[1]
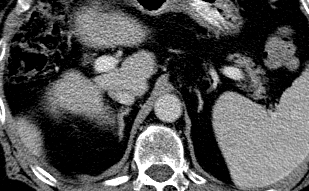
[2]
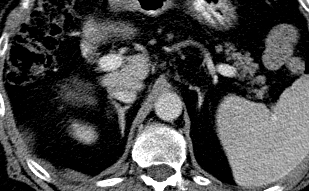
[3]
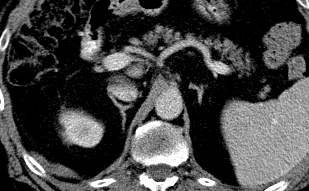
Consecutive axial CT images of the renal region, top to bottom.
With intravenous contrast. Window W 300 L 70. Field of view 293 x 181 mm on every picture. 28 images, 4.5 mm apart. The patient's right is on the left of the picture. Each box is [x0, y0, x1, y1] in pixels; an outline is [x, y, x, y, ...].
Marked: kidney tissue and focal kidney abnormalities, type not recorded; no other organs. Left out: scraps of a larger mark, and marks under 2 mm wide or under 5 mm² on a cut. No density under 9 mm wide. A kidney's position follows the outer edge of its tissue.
Right kidney: first seen on image 2. Images 1 to 3: no lesion recorded.
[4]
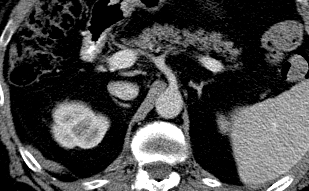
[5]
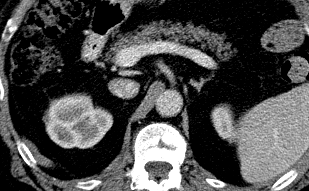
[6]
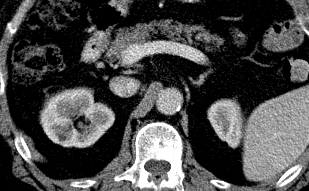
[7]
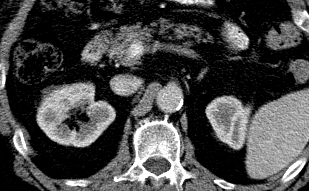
The left kidney comes into view on image 4. On image 4, right kidney [51, 101, 112, 151] and left kidney [215, 113, 229, 135]. The right kidney has a lesion of 9 x 8 mm, posterolateral upper pole, seen from image 5 to 6; on image 6 it is at [56, 132, 67, 143].
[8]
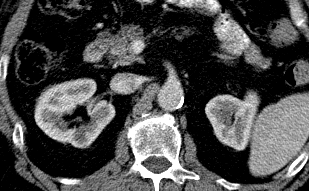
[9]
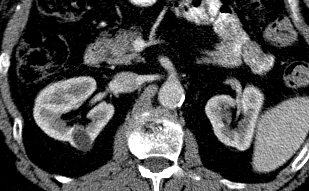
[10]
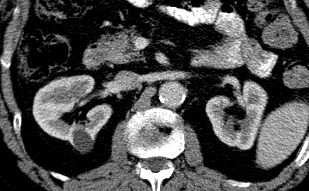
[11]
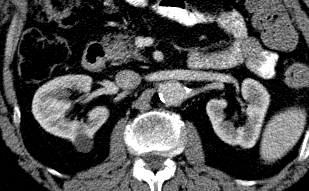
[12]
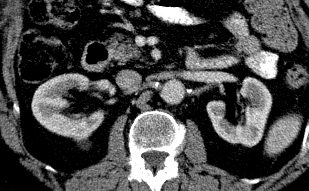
Image 11: right kidney outline [65, 75, 86, 75, 92, 78, 90, 91, 84, 92, 72, 89, 69, 90, 69, 93, 62, 99, 66, 107, 64, 107, 61, 110, 61, 111, 66, 119, 70, 121, 83, 121, 85, 123, 88, 113, 95, 108, 105, 107, 109, 110, 109, 116, 107, 117, 104, 124, 95, 133, 93, 138, 85, 133, 81, 132, 76, 135, 74, 139, 74, 144, 68, 139, 60, 138, 59, 136, 50, 133, 43, 128, 36, 120, 32, 110, 33, 99, 37, 90, 49, 81, 52, 81, 57, 77] and left kidney [204, 76, 272, 150]. The right kidney has a lesion of 28 x 19 mm, posterior part, at the junction of the interpolar region and upper pole, on images 8 to 12, widest on image 10 at [70, 125, 95, 155]; attenuation near 10 HU, darker than the nearby kidney tissue (about 110 HU).
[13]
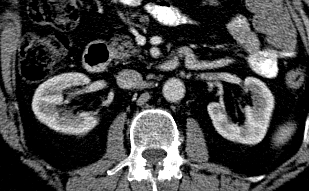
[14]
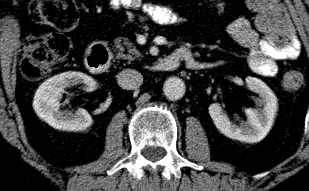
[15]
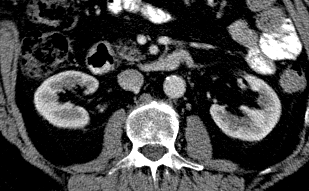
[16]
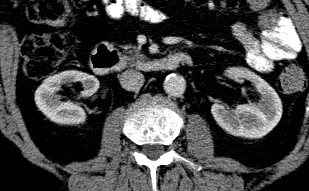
On image 13, right kidney [30, 71, 101, 138] and left kidney [206, 75, 276, 147].
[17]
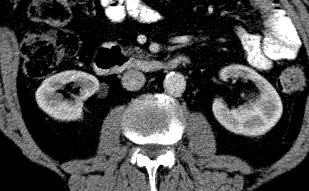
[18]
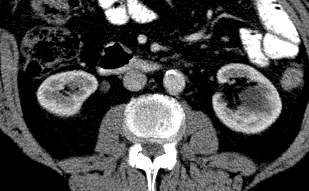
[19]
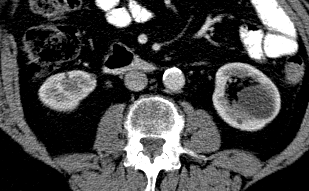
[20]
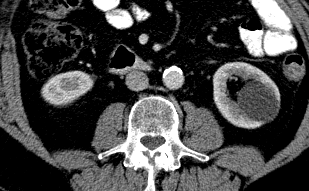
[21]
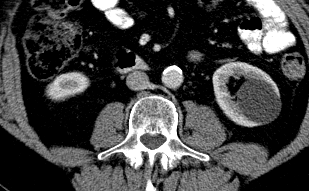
Image 20: right kidney [40, 68, 96, 108] and left kidney outline [231, 62, 248, 63, 262, 70, 271, 78, 280, 91, 281, 103, 278, 102, 278, 98, 275, 92, 268, 84, 257, 82, 250, 83, 245, 78, 239, 76, 232, 77, 227, 84, 227, 91, 231, 101, 238, 103, 242, 111, 253, 121, 259, 123, 265, 122, 266, 125, 255, 129, 238, 127, 230, 123, 218, 110, 214, 101, 214, 74, 219, 67]. Lesion of the right kidney, anterior lower pole, 6 x 3 mm, on image 19 at [63, 71, 69, 79]. Lesion of the left kidney, posterior interpolar region, 8 x 6 mm, on images 18 to 19, widest on image 19 at [235, 116, 244, 126]. Lesion of the right kidney, medial lower pole, 7 x 6 mm, on images 19 to 20, widest on image 19 at [89, 72, 98, 80]. A further lesion on the left goes on past image 21.
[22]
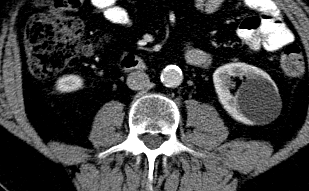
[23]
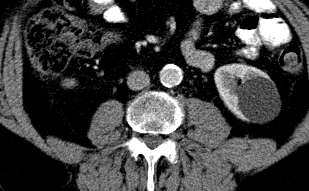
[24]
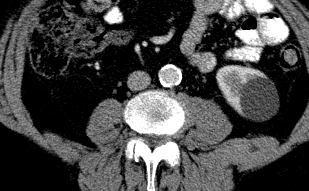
Image 24: left kidney outline [226, 66, 242, 66, 251, 68, 265, 75, 265, 77, 257, 77, 251, 80, 240, 90, 239, 92, 240, 107, 245, 116, 228, 102, 217, 83, 217, 72, 221, 68]. A lesion on the left continues beyond image 24. The right kidney ends on image 23.
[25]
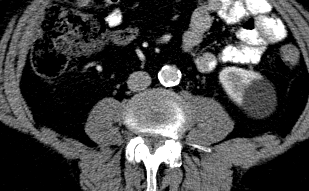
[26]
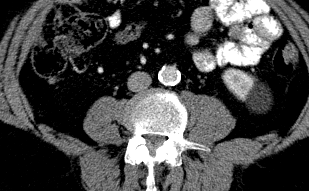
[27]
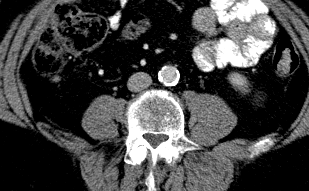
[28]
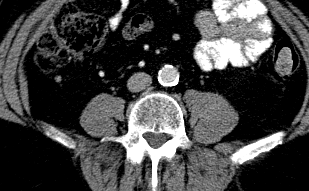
Image 27: left kidney [227, 70, 251, 94]. 48 x 44 mm lesion of the left kidney, posterolateral lower pole, seen from image 17 to 27; on image 23 it is at outline [256, 76, 266, 76, 273, 81, 279, 92, 282, 102, 280, 114, 268, 123, 255, 123, 249, 121, 241, 114, 237, 105, 237, 97, 235, 90, 243, 82]; mean about 5 HU, close to water in density, lower than the kidney tissue beside it (about 100 HU). The left kidney ends on image 27.
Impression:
The right kidney measures about 11.5 cm from pole to pole (tissue volume about 170 mL), with four marked lesions.
The left kidney measures about 12 cm from pole to pole (tissue volume about 160 mL), with two marked lesions.